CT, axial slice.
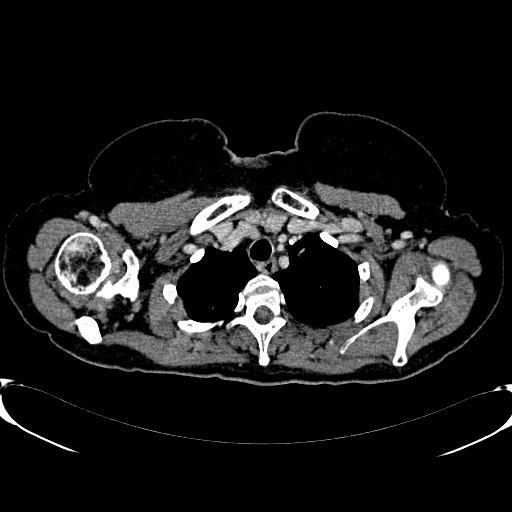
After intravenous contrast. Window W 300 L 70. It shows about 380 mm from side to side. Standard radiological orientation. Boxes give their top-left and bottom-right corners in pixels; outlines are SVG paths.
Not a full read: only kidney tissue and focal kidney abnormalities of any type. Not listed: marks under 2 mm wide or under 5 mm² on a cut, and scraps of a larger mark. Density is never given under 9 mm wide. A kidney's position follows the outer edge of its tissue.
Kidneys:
The slice lies above the level of the kidneys, by about 18 cm; no kidney tissue is cut.